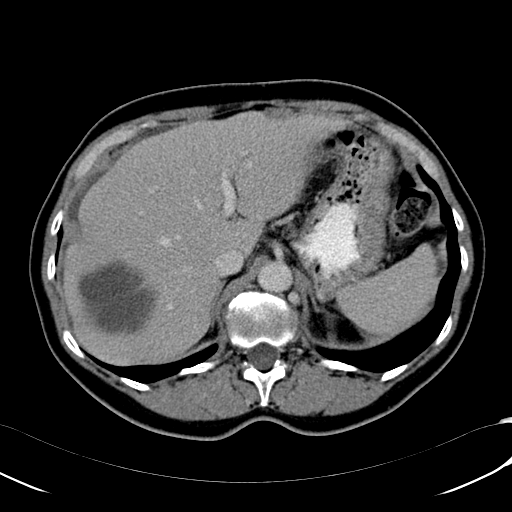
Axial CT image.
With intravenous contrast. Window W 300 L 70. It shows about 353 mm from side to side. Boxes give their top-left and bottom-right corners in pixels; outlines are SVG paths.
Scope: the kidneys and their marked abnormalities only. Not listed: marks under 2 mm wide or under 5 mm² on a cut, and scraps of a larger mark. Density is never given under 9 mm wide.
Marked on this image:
No right kidney on this image. On the left, this cut meets only the focal lesion; it joins the kidney tissue on other slices.
6 x 6 mm focal lesion of the left kidney, at x1=326 y1=331 x2=337 y2=342.